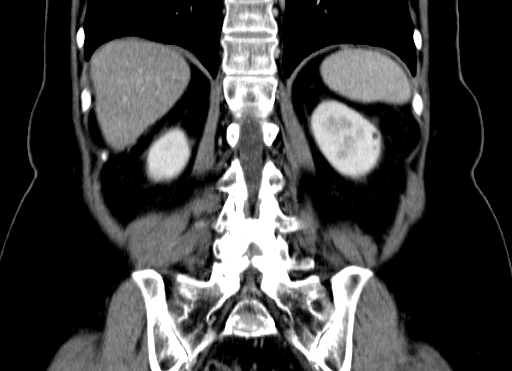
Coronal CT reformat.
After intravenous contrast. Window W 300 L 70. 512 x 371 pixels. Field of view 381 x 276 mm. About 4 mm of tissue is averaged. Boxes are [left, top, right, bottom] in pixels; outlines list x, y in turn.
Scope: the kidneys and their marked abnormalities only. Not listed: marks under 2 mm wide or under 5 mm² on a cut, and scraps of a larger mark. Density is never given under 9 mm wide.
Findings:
Right kidney tissue: [145, 128, 191, 183]. The left renal parenchyma is at [309, 98, 382, 183].
The left kidney has a lesion of 5 x 5 mm, lateral part, at [372, 131, 380, 140].